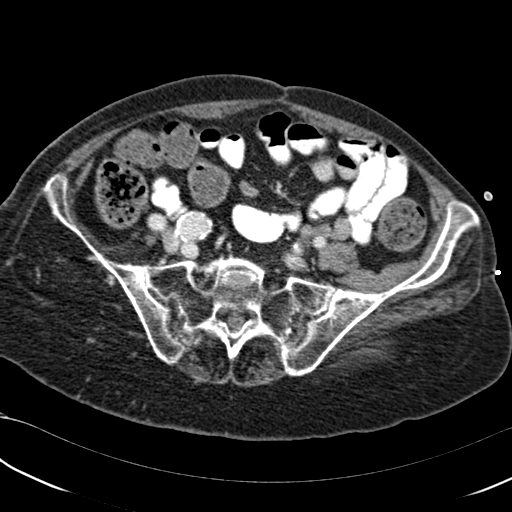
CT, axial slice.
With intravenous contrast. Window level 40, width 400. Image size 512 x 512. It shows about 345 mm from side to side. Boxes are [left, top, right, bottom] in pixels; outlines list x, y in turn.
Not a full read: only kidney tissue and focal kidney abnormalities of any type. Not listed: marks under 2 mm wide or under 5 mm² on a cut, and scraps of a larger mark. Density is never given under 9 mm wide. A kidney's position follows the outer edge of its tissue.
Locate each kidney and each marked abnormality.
This slice is about 9 cm below the level of the kidney and shows no kidney.